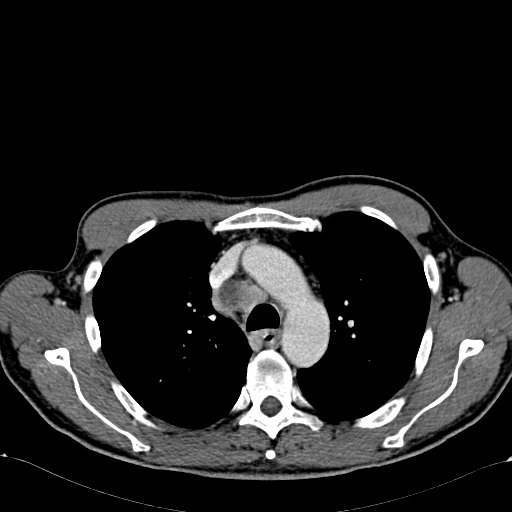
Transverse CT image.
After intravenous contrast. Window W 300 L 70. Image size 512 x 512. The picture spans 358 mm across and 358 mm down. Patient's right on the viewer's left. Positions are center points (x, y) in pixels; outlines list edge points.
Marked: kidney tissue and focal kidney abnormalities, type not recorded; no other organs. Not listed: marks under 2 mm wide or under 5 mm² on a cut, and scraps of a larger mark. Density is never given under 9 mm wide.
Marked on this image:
The slice lies above the level of the kidney, by about 20 cm; no kidney tissue is cut.